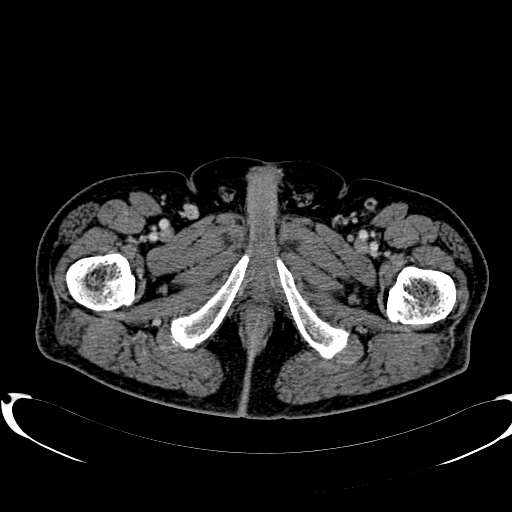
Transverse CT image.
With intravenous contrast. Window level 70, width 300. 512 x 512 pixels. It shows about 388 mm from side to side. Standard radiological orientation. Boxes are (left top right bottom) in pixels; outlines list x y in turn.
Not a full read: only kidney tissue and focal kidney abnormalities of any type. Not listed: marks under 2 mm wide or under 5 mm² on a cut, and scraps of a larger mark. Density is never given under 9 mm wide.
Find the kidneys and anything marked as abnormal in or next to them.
The slice lies below the level of the kidneys, by roughly 21 cm; no kidney tissue is cut.